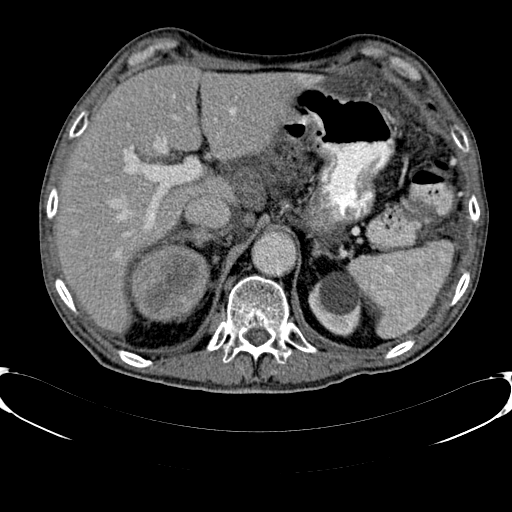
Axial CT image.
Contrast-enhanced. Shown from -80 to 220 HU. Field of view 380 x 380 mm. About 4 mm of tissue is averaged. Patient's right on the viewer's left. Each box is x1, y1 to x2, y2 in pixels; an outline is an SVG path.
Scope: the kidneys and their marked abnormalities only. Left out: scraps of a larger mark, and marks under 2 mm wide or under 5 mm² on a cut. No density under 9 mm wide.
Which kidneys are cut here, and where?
Right kidney x1=129 y1=244 x2=208 y2=321. Left kidney tissue: outline M319 281L321 282L319 286L318 293L322 304L333 314L341 317L351 313L355 309L361 294L362 305L360 313L355 324L354 330L350 335L339 336L328 332L313 315L309 307V296L312 289Z, cut through its upper pole.
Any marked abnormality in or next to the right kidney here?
No. The right kidney shows no marked focal abnormality here.
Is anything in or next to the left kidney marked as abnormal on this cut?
Yes. Focal abnormality of the left kidney, anterior part, 35 by 30 mm, at x1=317 y1=269 x2=360 y2=318; mean about 10 HU, close to water in density.